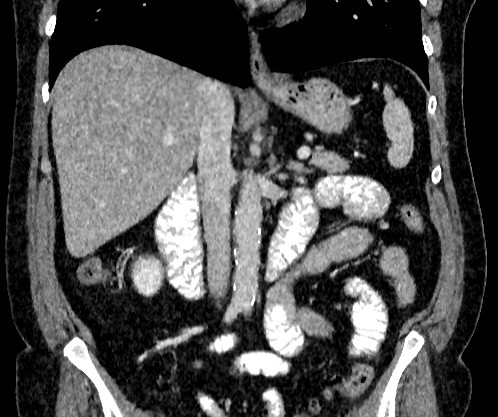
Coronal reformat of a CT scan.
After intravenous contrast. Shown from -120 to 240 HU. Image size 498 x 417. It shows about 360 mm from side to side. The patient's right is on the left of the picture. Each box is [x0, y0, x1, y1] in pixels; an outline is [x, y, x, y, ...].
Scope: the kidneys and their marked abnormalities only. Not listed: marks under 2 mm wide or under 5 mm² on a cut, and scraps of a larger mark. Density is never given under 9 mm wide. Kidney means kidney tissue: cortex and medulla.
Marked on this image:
Right kidney tissue: [132, 257, 163, 296]. The left kidney is not seen on this cut.
No focal abnormality is recorded in the right kidney on this cut.